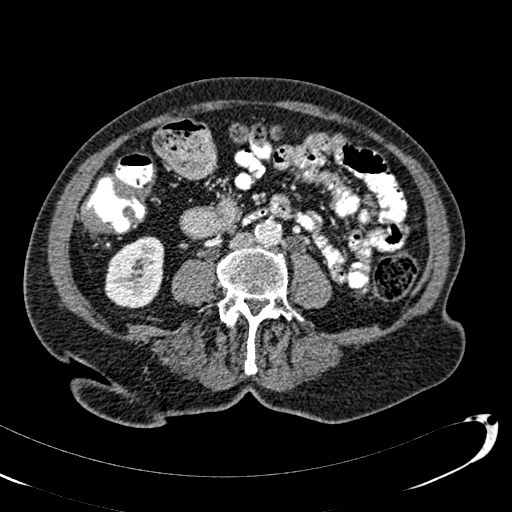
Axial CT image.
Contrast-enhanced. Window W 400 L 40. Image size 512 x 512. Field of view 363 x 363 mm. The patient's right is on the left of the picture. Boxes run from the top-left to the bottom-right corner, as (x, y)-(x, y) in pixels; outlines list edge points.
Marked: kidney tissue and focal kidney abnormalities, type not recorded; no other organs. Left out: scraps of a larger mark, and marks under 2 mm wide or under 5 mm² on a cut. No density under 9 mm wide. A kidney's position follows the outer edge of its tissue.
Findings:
The right renal parenchyma is at (104, 235)-(166, 309); the slice crosses its lower pole. No left kidney on this image.
No lesion is recorded in the right kidney on this cut.